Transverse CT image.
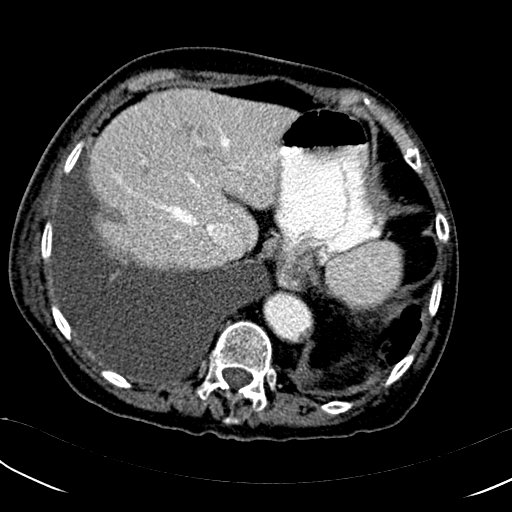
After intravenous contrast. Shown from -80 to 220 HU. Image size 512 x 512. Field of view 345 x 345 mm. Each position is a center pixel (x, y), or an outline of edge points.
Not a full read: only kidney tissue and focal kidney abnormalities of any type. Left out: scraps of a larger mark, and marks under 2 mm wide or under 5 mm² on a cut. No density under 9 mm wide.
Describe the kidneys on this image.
The slice lies above the level of the kidney, by less than 3 cm; no kidney tissue is cut.